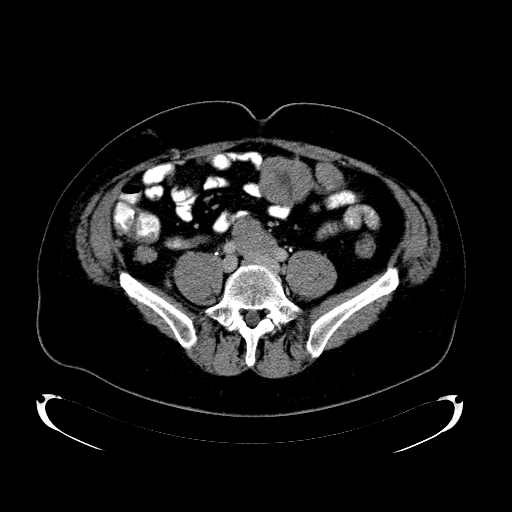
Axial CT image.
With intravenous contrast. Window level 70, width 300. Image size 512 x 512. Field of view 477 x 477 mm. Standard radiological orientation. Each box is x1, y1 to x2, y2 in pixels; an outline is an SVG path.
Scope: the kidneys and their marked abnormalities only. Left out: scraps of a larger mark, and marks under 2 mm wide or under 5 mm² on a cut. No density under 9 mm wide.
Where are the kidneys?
This slice is about 7 cm below the level of the kidneys and shows no kidney.
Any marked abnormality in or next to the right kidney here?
No.
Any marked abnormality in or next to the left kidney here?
No.